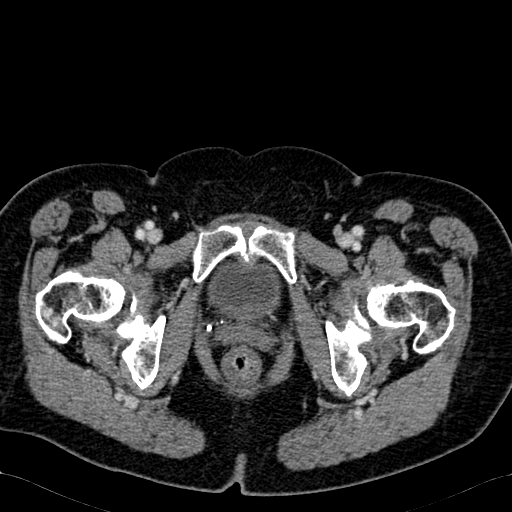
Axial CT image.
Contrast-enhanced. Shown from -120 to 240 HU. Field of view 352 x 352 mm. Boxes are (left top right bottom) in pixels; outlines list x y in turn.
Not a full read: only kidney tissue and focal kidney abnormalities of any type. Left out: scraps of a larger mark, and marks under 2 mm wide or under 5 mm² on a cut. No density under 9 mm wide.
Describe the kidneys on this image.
The slice lies below the level of the kidney, by roughly 18 cm; no kidney tissue is cut.